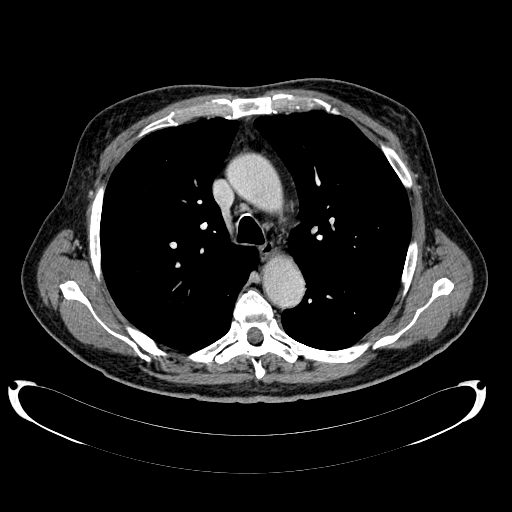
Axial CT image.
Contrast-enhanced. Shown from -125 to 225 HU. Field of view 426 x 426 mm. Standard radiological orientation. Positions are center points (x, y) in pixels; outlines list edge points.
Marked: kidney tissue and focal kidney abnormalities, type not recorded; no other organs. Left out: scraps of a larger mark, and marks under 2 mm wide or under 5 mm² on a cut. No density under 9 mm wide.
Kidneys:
The slice lies above the level of the kidneys, by about 18 cm; no kidney tissue is cut.